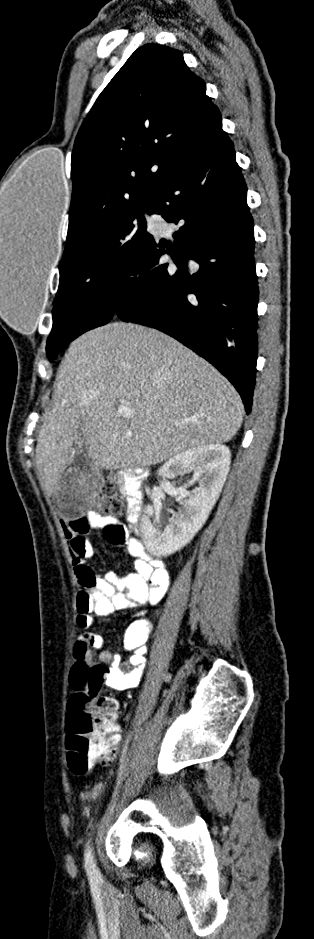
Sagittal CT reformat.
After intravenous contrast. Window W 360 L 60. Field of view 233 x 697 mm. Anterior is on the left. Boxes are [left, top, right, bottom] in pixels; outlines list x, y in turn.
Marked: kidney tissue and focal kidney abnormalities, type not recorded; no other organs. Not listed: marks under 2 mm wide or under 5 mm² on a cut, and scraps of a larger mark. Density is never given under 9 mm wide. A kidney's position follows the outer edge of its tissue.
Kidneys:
Right kidney [138, 440, 233, 557].